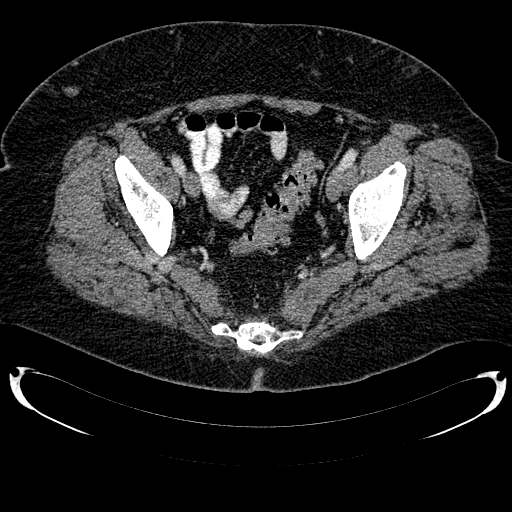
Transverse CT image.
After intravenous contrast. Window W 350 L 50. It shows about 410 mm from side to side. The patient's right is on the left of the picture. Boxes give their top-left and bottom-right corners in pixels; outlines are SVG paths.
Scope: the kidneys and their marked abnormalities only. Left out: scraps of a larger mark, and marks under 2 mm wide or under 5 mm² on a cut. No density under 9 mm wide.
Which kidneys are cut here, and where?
The slice lies below the level of the kidney, by about 11 cm; no kidney tissue is cut.
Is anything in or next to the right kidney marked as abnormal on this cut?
No.
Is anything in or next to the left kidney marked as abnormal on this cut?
No.